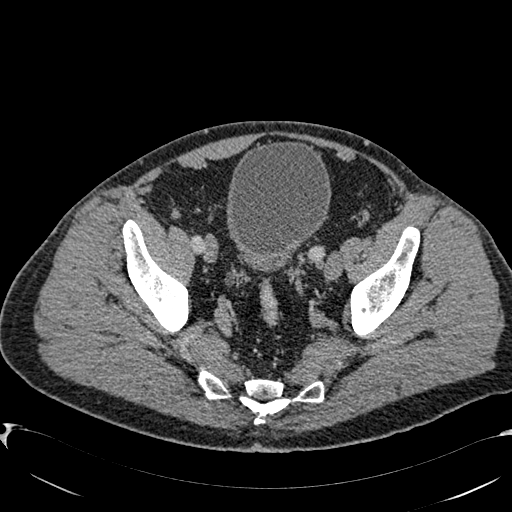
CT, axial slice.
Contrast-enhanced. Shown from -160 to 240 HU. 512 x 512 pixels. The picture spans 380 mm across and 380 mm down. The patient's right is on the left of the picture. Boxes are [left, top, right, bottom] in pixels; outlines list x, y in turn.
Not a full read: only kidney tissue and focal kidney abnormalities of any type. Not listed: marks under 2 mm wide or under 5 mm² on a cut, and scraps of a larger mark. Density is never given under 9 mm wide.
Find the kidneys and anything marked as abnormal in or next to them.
The slice lies below the level of the kidney, by roughly 13 cm; no kidney tissue is cut.